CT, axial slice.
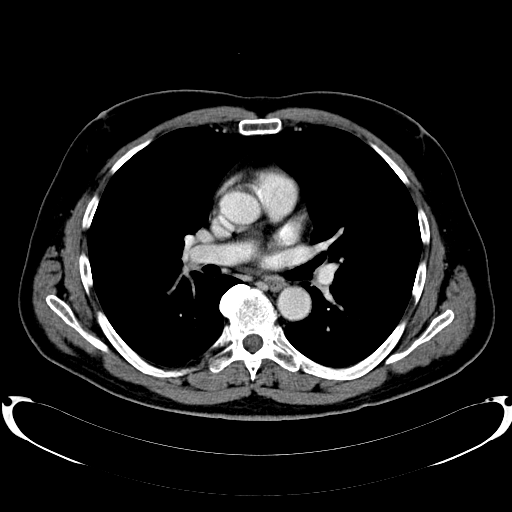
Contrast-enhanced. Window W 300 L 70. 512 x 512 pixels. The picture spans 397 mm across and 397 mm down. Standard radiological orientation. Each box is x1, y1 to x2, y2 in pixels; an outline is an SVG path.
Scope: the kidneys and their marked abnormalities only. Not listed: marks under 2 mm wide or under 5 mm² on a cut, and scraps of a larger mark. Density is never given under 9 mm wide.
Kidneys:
No kidney is on this slice, which lies about 15 cm above the level of the kidneys.